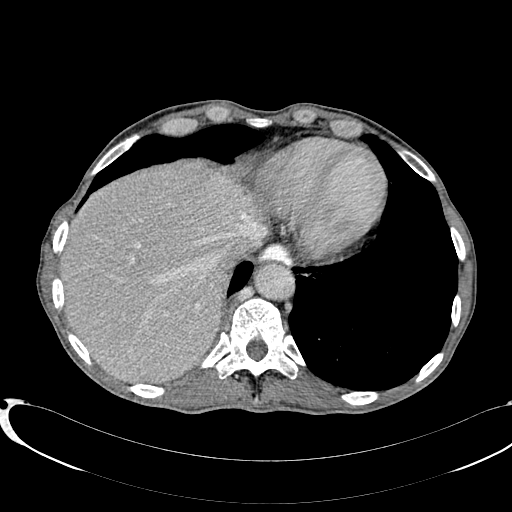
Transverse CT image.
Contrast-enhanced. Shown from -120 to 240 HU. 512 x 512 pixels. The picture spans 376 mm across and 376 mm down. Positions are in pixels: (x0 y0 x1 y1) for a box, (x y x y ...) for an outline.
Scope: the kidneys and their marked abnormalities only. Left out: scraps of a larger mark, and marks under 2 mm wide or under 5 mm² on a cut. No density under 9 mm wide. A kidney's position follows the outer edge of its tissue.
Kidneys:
The slice lies above the level of the kidneys, by less than 3 cm; no kidney tissue is cut.